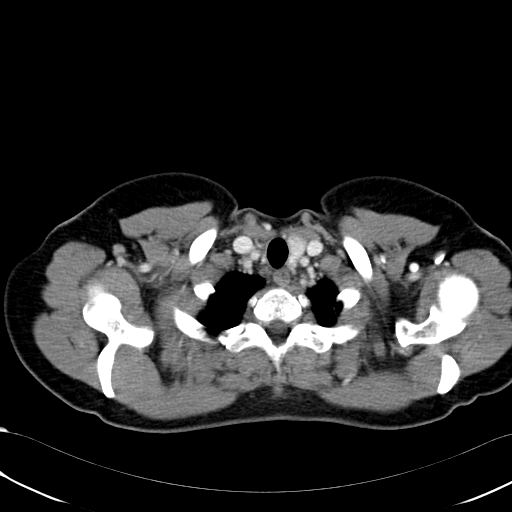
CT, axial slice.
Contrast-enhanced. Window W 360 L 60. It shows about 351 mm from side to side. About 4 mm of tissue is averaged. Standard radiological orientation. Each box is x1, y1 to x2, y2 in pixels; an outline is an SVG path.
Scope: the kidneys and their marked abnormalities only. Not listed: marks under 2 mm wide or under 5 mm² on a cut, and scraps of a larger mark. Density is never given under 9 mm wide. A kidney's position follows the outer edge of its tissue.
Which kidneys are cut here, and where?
This slice is roughly 22 cm above the level of the kidneys and shows no kidney.
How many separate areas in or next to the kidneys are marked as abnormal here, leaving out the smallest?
None.